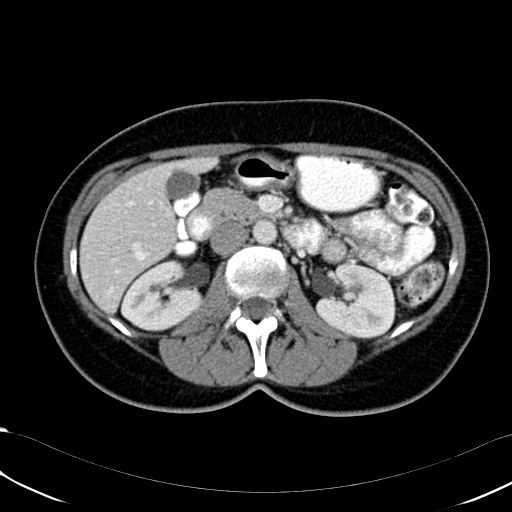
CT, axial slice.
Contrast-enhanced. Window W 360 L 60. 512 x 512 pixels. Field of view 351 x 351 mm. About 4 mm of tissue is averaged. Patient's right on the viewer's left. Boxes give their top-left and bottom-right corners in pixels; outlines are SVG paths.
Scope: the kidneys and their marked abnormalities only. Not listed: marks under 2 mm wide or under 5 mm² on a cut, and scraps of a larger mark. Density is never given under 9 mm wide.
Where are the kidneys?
Right kidney x1=119 y1=259 x2=202 y2=333, cut through its mid portion. Left kidney tissue: x1=315 y1=262 x2=397 y2=340; the slice crosses its mid portion.
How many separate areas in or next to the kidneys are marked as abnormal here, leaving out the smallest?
None to list on this cut.
No focal abnormality is marked in the right kidney on this image.